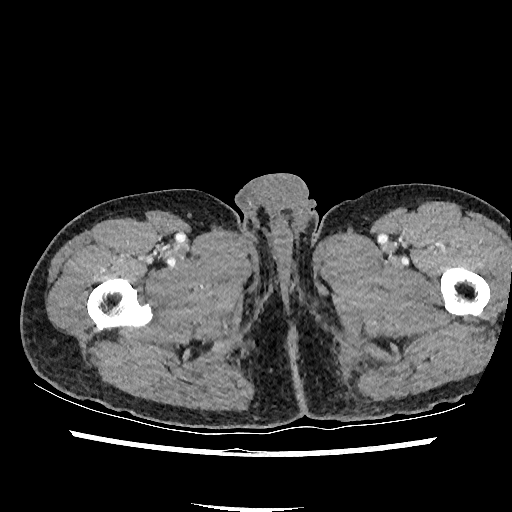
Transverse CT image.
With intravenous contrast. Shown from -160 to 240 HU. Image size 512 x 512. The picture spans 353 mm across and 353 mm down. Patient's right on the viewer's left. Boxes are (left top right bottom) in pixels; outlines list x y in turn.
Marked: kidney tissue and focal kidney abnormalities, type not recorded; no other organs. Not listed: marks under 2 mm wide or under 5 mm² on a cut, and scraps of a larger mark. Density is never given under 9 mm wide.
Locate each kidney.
The slice lies below the level of the kidneys, by roughly 26 cm; no kidney tissue is cut.
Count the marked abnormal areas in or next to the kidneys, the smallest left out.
None.